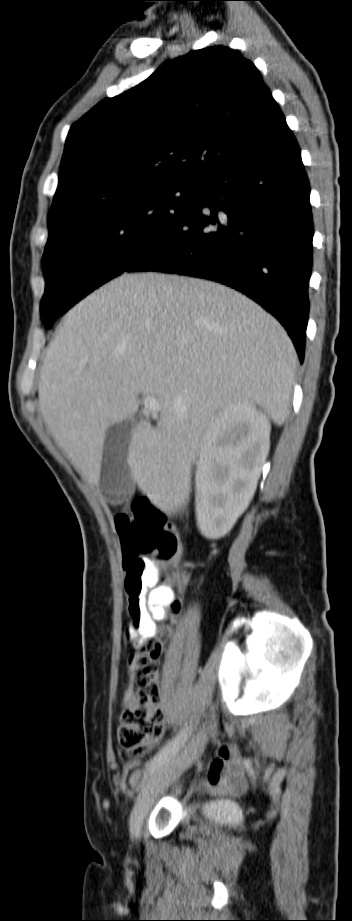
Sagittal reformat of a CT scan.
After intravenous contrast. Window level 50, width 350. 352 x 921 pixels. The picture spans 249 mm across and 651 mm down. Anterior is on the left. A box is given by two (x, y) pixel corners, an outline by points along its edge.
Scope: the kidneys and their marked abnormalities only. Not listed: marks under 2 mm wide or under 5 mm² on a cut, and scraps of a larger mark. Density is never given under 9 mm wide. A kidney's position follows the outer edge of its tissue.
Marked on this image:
Right kidney tissue: outline (235, 402) (247, 403) (261, 411) (266, 417) (271, 426) (270, 451) (263, 465) (262, 473) (249, 506) (239, 517) (238, 521) (226, 536) (212, 540) (205, 537) (198, 528) (197, 513) (195, 509) (196, 470) (201, 448) (212, 425) (220, 413) (229, 405).
The right kidney shows no marked focal abnormality here.